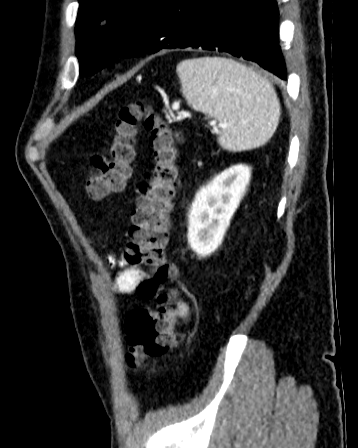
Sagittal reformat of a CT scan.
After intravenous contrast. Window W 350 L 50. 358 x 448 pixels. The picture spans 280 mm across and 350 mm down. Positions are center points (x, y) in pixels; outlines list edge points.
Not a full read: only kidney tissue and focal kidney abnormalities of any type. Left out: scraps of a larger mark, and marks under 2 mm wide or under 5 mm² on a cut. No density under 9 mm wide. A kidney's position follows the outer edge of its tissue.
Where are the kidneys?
Left kidney tissue: outline (233, 165) (245, 165) (250, 168) (251, 175) (249, 184) (239, 206) (231, 219) (231, 222) (221, 245) (215, 252) (208, 256) (201, 257) (191, 249) (187, 239) (190, 207) (196, 193) (200, 188) (206, 185) (214, 176).
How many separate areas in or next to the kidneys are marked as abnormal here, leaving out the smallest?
None.
No focal lesion is recorded in the left kidney on this cut.